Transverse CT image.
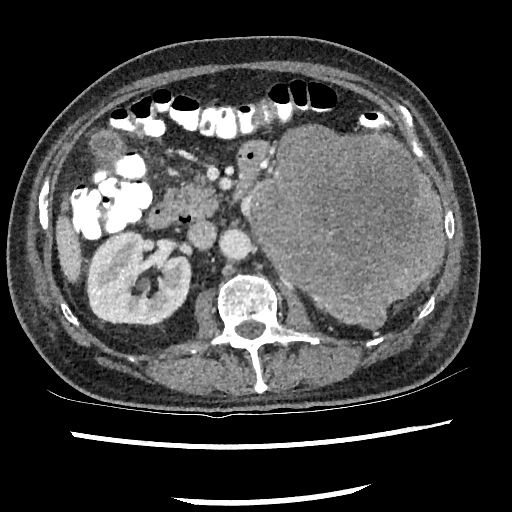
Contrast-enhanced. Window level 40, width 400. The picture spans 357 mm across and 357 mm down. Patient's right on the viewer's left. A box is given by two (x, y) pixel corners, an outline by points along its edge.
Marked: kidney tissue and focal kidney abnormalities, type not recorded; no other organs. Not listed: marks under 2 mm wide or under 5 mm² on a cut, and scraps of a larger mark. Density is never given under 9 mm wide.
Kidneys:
Right kidney (85, 229)-(194, 328); the slice crosses its mid portion. On the left, this cut meets only the abnormality; it joins the kidney tissue on other slices.
151 x 126 mm abnormality of the left kidney, outline (307, 125) (327, 127) (333, 130) (335, 133) (334, 133) (338, 136) (354, 136) (363, 134) (389, 135) (389, 138) (399, 143) (409, 153) (414, 160) (424, 181) (434, 196) (435, 198) (437, 195) (438, 199) (440, 200) (440, 218) (441, 218) (441, 212) (443, 237) (445, 240) (445, 252) (442, 258) (442, 267) (438, 269) (438, 273) (436, 272) (414, 293) (404, 296) (407, 298) (398, 298) (394, 300) (386, 308) (387, 317) (384, 326) (381, 328) (371, 329) (361, 327) (364, 325) (359, 324) (345, 323) (323, 307) (312, 302) (310, 296) (305, 291) (290, 285) (283, 278) (256, 233) (252, 218) (252, 200) (256, 191) (263, 181) (268, 180) (275, 173) (278, 143) (290, 131); average density 50 HU.
No abnormality is recorded in the right kidney on this cut.